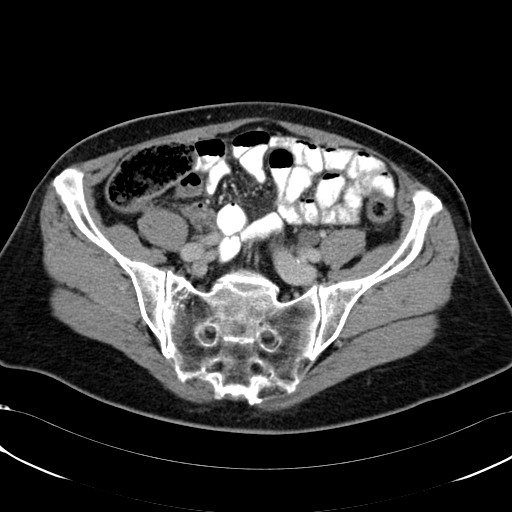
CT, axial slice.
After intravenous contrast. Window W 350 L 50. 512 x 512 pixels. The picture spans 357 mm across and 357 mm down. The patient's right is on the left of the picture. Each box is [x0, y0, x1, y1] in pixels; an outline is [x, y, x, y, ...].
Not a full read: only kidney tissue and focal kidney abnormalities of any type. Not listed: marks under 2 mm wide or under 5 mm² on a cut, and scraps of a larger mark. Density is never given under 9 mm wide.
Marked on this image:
No kidney is on this slice, which lies roughly 5 cm below the level of the kidneys.